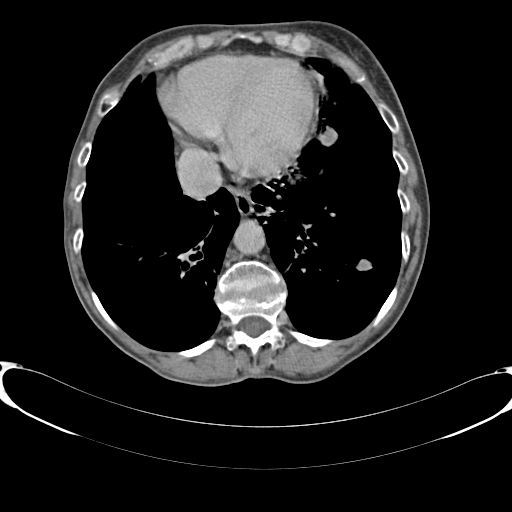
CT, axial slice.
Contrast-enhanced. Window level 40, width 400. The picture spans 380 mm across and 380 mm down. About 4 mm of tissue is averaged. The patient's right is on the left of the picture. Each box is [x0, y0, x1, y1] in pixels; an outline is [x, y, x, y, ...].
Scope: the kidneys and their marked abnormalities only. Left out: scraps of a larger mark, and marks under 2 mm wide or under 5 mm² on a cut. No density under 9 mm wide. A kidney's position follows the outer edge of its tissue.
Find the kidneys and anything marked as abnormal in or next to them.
The slice lies above the level of the kidneys, by less than 3 cm; no kidney tissue is cut.